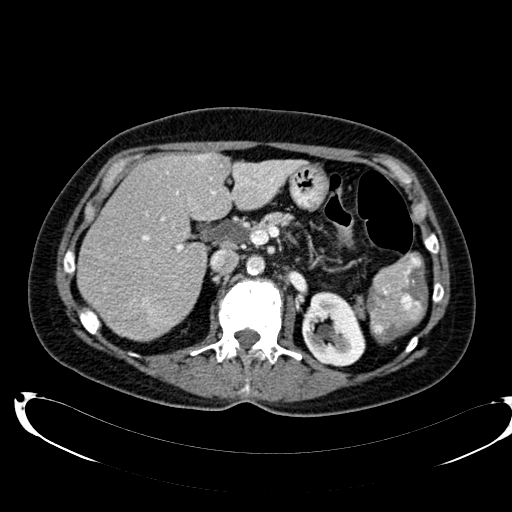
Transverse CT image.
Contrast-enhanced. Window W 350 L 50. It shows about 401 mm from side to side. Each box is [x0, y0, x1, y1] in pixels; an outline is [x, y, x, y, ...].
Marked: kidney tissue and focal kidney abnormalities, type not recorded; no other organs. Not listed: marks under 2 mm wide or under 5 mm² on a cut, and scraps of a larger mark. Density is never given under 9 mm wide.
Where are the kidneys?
The right kidney ends at about this level. Left kidney tissue: outline [318, 294, 329, 294, 340, 297, 348, 303, 356, 316, 360, 331, 363, 335, 364, 348, 361, 356, 350, 365, 335, 366, 320, 361, 308, 350, 308, 347, 304, 342, 304, 337, 302, 334, 304, 321, 306, 319, 308, 311, 311, 309, 312, 298].
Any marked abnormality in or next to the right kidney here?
No.
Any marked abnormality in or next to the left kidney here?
No. No lesion is recorded in the left kidney on this cut.